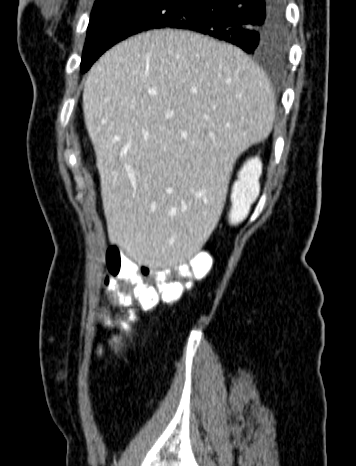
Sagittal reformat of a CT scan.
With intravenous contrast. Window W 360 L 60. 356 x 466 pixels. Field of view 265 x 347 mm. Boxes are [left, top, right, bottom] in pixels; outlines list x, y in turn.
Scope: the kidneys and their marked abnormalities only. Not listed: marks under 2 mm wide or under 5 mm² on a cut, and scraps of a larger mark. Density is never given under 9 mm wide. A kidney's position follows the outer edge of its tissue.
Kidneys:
The right renal parenchyma is at [225, 155, 264, 226].
No focal abnormality is marked in the right kidney on this image.